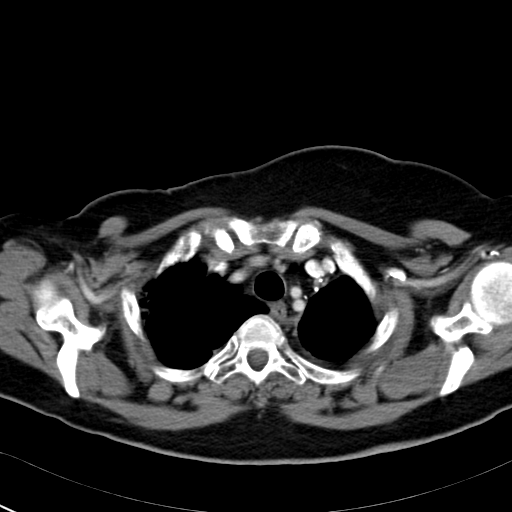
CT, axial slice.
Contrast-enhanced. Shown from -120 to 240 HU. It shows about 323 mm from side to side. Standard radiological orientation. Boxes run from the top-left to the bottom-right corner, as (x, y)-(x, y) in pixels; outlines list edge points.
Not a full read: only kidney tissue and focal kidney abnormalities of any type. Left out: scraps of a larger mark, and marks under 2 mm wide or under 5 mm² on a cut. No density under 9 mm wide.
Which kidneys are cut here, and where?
The slice lies above the level of the kidneys, by roughly 23 cm; no kidney tissue is cut.
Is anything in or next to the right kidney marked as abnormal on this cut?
No.
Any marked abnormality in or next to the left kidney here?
No.